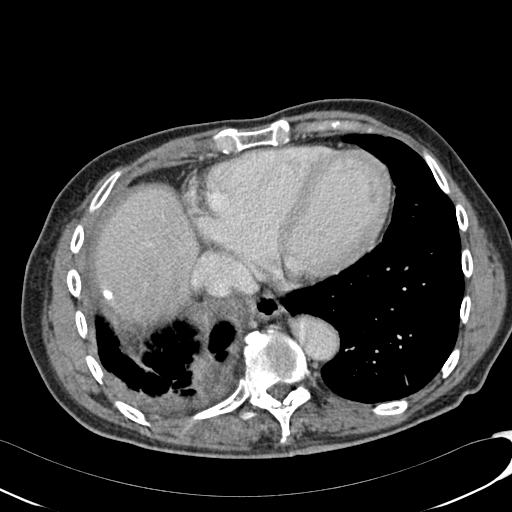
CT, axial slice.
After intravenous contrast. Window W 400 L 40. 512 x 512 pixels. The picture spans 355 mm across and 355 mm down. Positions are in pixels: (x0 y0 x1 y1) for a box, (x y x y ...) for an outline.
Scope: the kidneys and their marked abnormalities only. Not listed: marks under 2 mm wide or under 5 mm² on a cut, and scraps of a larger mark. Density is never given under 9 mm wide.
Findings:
This slice is roughly 6 cm above the level of the kidneys and shows no kidney.